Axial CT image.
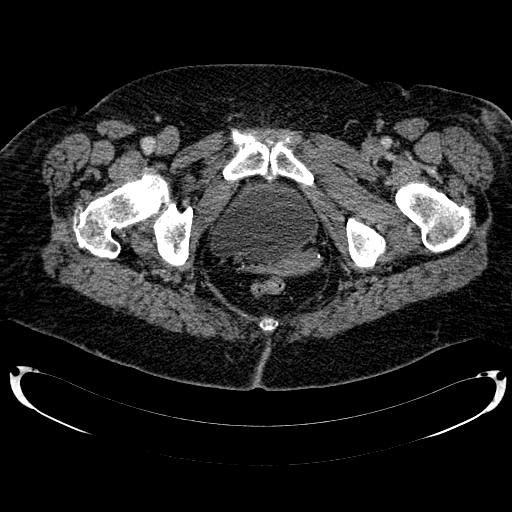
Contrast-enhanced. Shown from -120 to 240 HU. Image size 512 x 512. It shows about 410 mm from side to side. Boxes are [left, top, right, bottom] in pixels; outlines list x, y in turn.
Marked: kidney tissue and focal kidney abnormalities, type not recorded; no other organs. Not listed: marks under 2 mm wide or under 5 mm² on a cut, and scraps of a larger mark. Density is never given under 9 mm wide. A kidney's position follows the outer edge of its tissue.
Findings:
No kidney is on this slice, which lies about 18 cm below the level of the kidney.